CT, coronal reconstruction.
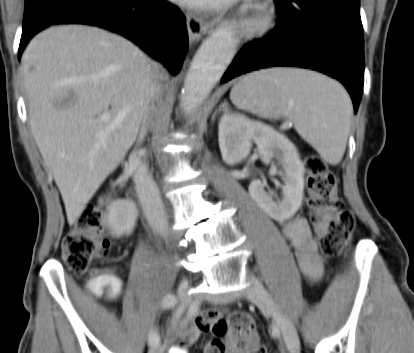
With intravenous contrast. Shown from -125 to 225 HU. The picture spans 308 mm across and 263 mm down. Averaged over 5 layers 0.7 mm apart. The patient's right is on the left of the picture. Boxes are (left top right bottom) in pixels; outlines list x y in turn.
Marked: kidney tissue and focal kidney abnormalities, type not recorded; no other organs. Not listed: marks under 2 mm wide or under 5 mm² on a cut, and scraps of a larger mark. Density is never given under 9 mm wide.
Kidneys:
Right kidney tissue: outline (121 198 131 199 138 206 138 214 136 218 135 227 133 230 129 234 124 234 120 236 108 227 108 224 105 219 112 202). Left kidney tissue: outline (227 114 258 120 276 131 284 134 295 144 298 154 305 167 305 186 303 199 297 212 294 216 285 222 278 223 267 216 255 202 248 191 252 180 258 179 264 184 265 188 269 192 275 194 274 197 276 199 281 198 283 193 281 170 273 161 265 165 261 159 262 157 258 154 256 143 254 141 249 142 252 144 252 149 249 155 241 162 236 164 227 164 224 161 219 149 218 126 219 120).
The left kidney shows no marked focal lesion here.